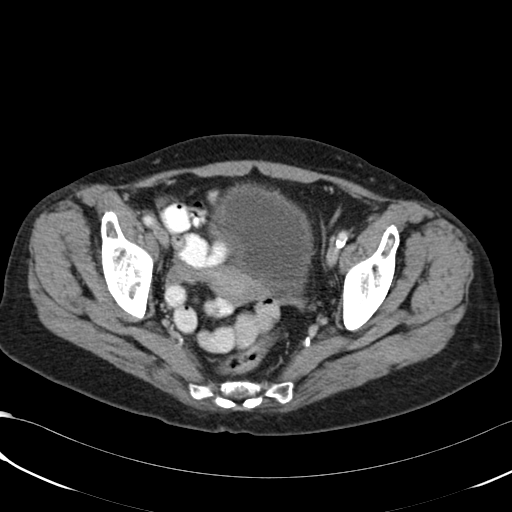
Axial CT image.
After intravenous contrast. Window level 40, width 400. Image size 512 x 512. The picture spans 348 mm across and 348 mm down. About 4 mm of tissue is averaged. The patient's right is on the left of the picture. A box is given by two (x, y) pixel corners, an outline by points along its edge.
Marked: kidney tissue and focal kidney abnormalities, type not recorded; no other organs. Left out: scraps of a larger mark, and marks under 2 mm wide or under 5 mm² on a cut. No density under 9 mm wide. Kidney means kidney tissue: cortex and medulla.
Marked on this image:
This slice is roughly 12 cm below the level of the kidneys and shows no kidney.